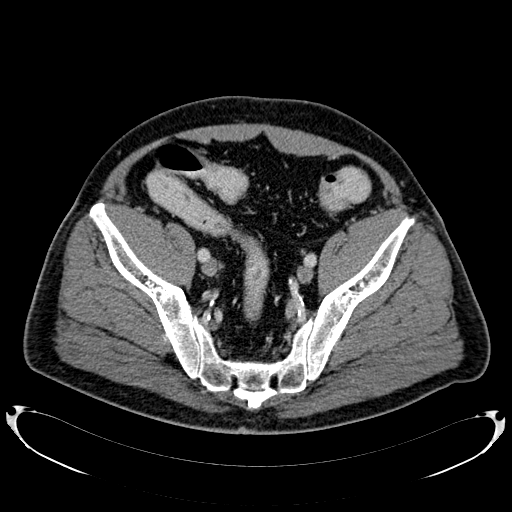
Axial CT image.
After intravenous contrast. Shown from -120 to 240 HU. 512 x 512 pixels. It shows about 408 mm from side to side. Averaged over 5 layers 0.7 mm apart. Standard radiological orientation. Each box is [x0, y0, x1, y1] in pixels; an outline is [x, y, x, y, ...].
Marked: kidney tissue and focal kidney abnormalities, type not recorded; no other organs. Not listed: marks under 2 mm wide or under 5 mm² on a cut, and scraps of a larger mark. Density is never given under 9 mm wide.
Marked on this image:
This slice is about 8 cm below the level of the kidneys and shows no kidney.